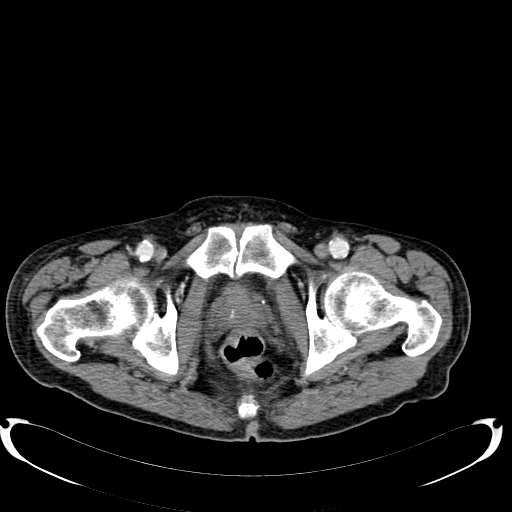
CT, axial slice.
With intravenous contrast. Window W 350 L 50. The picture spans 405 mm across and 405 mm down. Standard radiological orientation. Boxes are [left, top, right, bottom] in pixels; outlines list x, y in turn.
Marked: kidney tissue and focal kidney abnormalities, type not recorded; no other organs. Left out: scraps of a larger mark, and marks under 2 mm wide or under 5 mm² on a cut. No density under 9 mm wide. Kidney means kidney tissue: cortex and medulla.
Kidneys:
No kidney is on this slice, which lies about 17 cm below the level of the kidney.